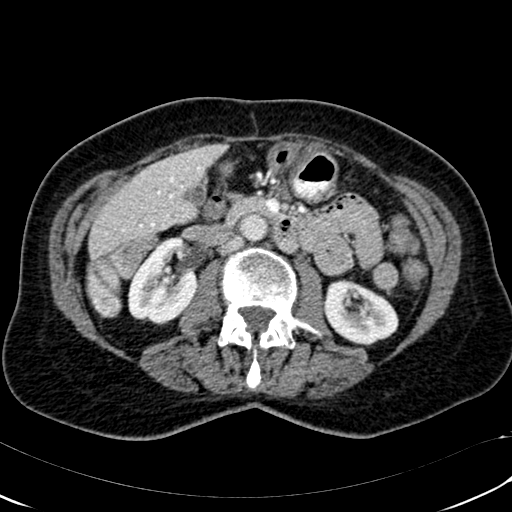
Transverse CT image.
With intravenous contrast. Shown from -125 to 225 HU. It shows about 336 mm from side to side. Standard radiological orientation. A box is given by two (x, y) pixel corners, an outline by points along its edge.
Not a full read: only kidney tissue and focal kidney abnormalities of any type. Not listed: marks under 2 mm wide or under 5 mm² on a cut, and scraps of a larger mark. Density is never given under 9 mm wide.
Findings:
Right kidney tissue: (126, 236)-(199, 328), at the level of its middle third. Left kidney tissue: (323, 280)-(400, 345).
No focal abnormality is marked in either kidney on this image.